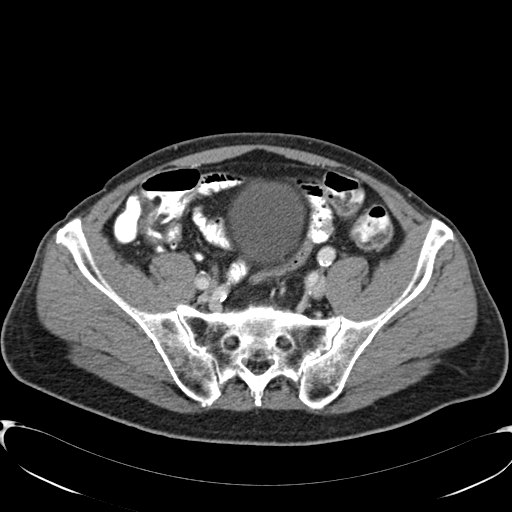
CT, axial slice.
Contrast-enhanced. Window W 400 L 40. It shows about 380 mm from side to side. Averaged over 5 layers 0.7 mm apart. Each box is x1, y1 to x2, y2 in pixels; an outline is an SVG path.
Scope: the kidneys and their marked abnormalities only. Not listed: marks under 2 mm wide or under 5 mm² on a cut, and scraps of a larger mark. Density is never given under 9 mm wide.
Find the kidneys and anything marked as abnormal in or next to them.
The slice lies below the level of the kidney, by about 9 cm; no kidney tissue is cut.